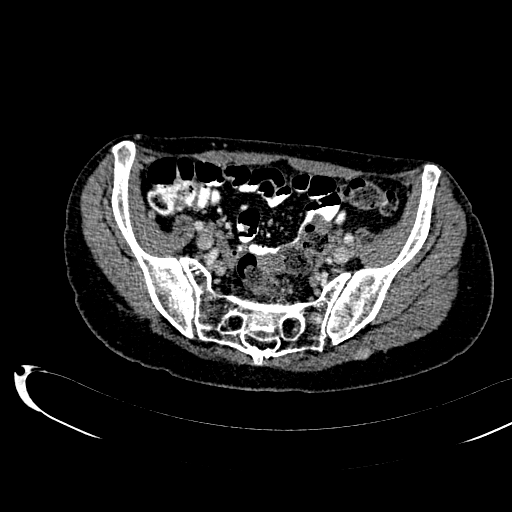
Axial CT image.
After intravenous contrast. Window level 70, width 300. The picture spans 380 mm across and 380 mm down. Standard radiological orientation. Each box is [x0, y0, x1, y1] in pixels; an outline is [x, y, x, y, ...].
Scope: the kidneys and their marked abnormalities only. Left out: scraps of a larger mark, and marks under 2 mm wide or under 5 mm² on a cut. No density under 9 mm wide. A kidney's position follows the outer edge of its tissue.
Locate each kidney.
The slice lies below the level of the kidneys, by roughly 12 cm; no kidney tissue is cut.
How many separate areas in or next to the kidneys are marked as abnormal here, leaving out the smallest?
None.